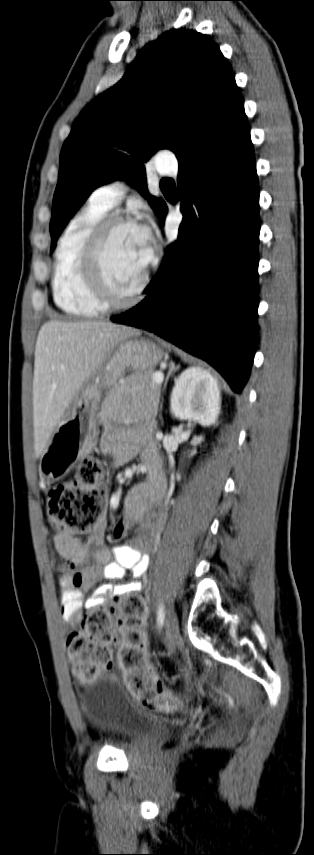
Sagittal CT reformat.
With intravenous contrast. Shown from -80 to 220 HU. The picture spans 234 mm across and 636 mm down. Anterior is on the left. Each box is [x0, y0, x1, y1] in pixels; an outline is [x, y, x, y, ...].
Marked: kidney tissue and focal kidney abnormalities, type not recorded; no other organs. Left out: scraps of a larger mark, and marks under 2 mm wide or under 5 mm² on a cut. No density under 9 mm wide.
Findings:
Left kidney tissue: outline [193, 367, 200, 367, 208, 371, 215, 378, 220, 390, 220, 420, 204, 427, 195, 421, 177, 419, 173, 415, 173, 410, 171, 406, 172, 392, 178, 378, 187, 369].